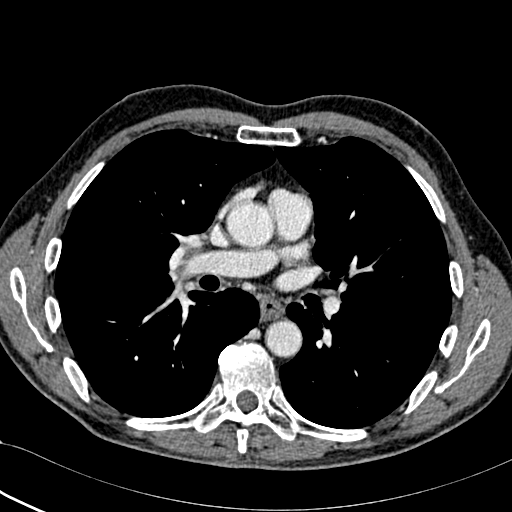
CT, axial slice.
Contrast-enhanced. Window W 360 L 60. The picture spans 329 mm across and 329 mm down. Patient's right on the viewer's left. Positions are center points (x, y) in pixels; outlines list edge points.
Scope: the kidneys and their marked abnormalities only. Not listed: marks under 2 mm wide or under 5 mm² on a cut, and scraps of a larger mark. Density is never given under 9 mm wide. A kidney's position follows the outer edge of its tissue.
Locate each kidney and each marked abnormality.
This slice is about 14 cm above the level of the kidney and shows no kidney.